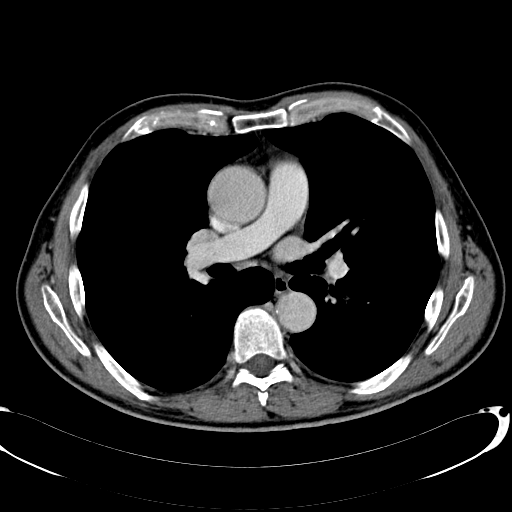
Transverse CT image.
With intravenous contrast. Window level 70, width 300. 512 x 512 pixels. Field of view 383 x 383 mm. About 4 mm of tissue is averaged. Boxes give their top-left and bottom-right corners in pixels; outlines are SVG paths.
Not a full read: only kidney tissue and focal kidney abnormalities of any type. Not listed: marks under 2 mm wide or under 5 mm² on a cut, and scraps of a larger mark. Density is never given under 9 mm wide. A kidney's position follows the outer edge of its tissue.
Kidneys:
This slice is roughly 16 cm above the level of the kidneys and shows no kidney.